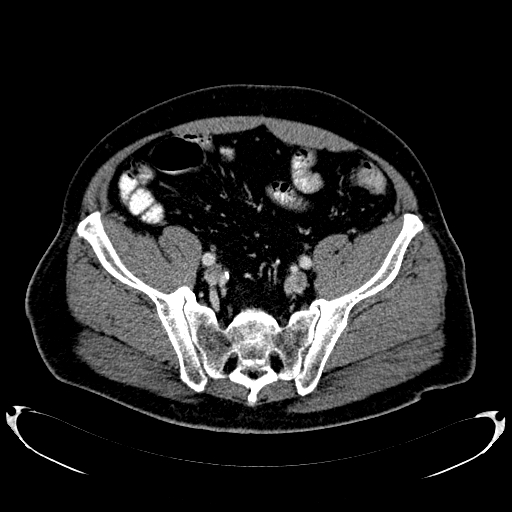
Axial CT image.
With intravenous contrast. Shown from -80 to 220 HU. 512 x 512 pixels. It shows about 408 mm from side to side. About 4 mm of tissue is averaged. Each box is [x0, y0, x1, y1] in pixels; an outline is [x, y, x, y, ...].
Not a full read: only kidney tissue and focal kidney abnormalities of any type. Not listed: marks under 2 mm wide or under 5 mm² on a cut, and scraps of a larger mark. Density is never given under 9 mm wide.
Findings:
No kidney is on this slice, which lies about 6 cm below the level of the kidneys.